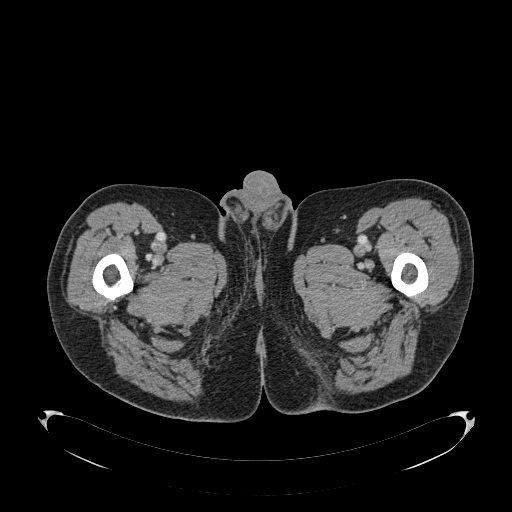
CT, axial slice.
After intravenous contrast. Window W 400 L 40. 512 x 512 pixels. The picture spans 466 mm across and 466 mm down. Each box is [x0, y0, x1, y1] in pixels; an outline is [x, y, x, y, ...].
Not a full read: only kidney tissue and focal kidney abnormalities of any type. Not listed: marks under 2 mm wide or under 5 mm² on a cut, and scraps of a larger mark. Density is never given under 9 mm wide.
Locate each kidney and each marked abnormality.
No kidney is on this slice, which lies about 30 cm below the level of the kidneys.